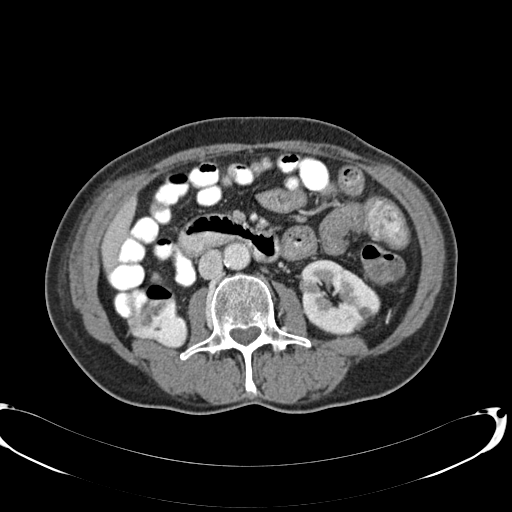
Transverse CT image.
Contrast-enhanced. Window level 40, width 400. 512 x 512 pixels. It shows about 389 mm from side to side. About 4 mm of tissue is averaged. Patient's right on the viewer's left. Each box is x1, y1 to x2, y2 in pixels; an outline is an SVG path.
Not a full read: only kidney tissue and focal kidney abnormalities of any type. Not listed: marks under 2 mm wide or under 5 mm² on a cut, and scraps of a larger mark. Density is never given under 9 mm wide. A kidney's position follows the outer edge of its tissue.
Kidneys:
The right renal fossa holds no kidney. Left kidney tissue: outline M317 261L334 262L362 279L378 297L379 309L375 316L351 333L343 335L328 332L313 323L306 315L303 306L302 292H316L318 290V287L308 280H302V273L305 267Z; the slice crosses its lower pole.
| Finding | Site and notes | Size | Density | Location |
|---|---|---|---|---|
| lesion, left kidney | medial part | 15 x 10 mm | attenuation near 75 HU, lower than the kidney tissue beside it (about 135 HU) | x1=298 y1=279 x2=319 y2=293 |
| lesion, left kidney | posterolateral part | 9 x 9 mm | - | x1=358 y1=306 x2=372 y2=319 |